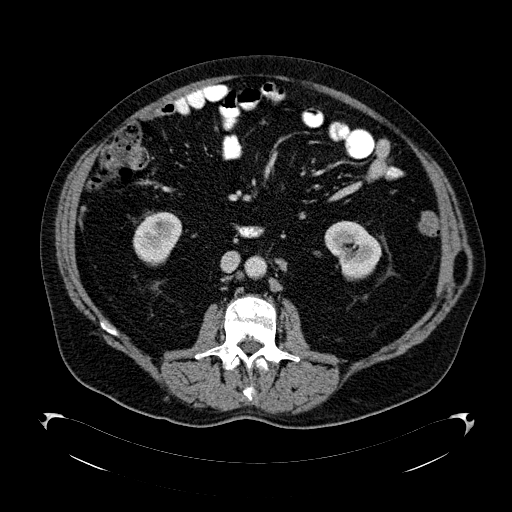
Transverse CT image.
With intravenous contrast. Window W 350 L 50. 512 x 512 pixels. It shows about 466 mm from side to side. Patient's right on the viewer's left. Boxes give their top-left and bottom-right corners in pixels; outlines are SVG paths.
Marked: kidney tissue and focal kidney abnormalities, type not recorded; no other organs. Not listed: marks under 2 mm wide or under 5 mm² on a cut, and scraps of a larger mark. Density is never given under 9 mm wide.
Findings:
Right kidney tissue: x1=132 y1=211 x2=184 y2=267. Left kidney x1=323 y1=219 x2=384 y2=281.
The right kidney has an abnormality of 6 mm, anterior part, at x1=155 y1=220 x2=163 y2=228.
No abnormality is recorded in the left kidney on this cut.